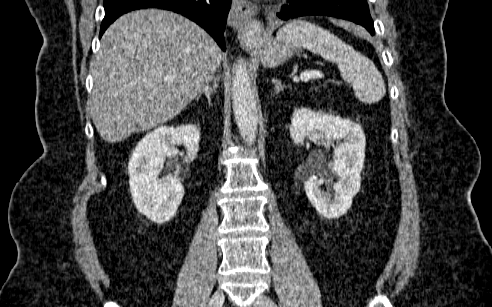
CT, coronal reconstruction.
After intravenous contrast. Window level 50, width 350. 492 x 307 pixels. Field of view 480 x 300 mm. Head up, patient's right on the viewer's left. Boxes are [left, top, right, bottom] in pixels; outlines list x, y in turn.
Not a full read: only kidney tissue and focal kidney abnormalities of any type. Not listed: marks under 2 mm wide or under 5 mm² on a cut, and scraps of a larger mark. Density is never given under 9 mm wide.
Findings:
Right kidney tissue: outline [183, 126, 196, 126, 199, 134, 199, 148, 196, 151, 197, 155, 192, 163, 187, 162, 189, 149, 184, 144, 172, 143, 171, 144, 173, 146, 166, 150, 166, 157, 161, 166, 161, 172, 158, 173, 158, 177, 176, 178, 178, 170, 178, 179, 183, 187, 183, 195, 172, 217, 161, 223, 152, 220, 142, 212, 140, 212, 136, 206, 130, 190, 128, 164, 131, 155, 137, 149, 135, 146, 138, 146, 139, 143, 146, 137, 146, 135, 148, 135, 151, 132, 154, 132, 155, 129, 159, 129, 161, 127, 172, 127, 174, 129, 177, 129]. Left kidney tissue: outline [300, 109, 316, 113, 320, 112, 322, 114, 335, 115, 343, 120, 356, 123, 364, 131, 365, 154, 360, 178, 361, 184, 349, 210, 339, 218, 324, 218, 311, 203, 310, 199, 306, 194, 305, 183, 308, 178, 317, 177, 318, 186, 321, 188, 320, 189, 328, 190, 332, 189, 332, 183, 335, 183, 341, 178, 336, 175, 335, 171, 332, 170, 334, 168, 334, 166, 328, 166, 333, 160, 332, 157, 334, 153, 334, 149, 332, 146, 336, 145, 331, 144, 322, 144, 320, 139, 323, 138, 324, 136, 321, 134, 320, 131, 309, 132, 304, 134, 306, 135, 306, 138, 304, 138, 301, 141, 296, 141, 293, 139, 291, 135, 292, 115].
No focal abnormality is marked in either kidney on this image.